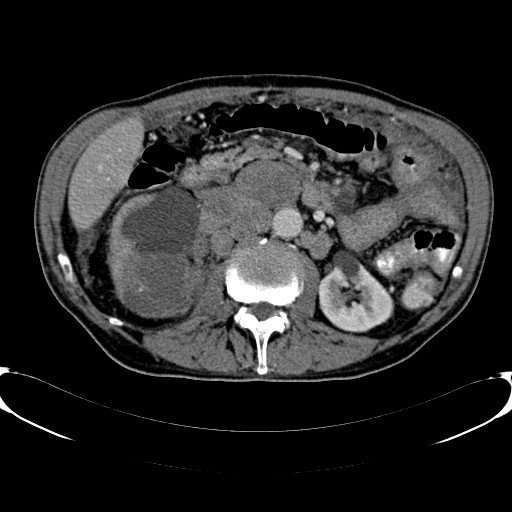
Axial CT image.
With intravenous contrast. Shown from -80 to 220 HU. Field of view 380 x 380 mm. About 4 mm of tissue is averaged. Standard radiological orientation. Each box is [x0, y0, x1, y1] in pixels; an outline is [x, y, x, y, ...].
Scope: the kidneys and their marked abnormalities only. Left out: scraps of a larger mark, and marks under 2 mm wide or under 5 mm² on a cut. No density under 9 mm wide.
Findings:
Right kidney tissue: outline [142, 194, 154, 195, 150, 206, 136, 217, 130, 218, 125, 223, 122, 230, 124, 236, 138, 252, 135, 253, 144, 255, 137, 260, 124, 275, 122, 299, 114, 285, 109, 262, 110, 225, 117, 211, 125, 202]. Left kidney tissue: outline [358, 262, 387, 290, 393, 302, 393, 313, 385, 323, 369, 331, 349, 332, 336, 327, 325, 316, 322, 311, 319, 300, 319, 288, 322, 280, 334, 269, 334, 266, 340, 268, 346, 276, 351, 277, 358, 272].
| Finding and side | Description | Size on this cut | Attenuation | Position |
|---|---|---|---|---|
| focal abnormality, right kidney | - | 56 by 50 mm | average density 30 HU, lower than the kidney tissue beside it (about 55 HU) | outline [144, 255, 178, 256, 183, 258, 186, 264, 190, 266, 193, 270, 193, 292, 188, 301, 187, 306, 181, 314, 165, 317, 138, 316, 128, 309, 124, 303, 122, 290, 123, 276, 132, 264] |
| focal abnormality, left kidney | anterior part | 22 by 16 mm | about 10 HU inside, near water density | outline [340, 251, 349, 251, 356, 258, 359, 265, 359, 270, 358, 273, 355, 276, 347, 277, 343, 274, 342, 271, 339, 268, 334, 266, 333, 258, 335, 254] |